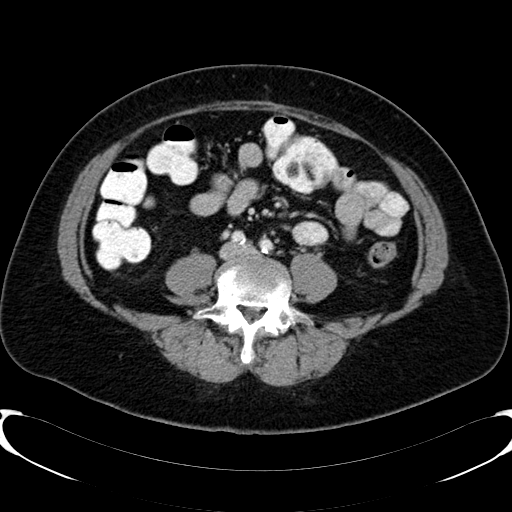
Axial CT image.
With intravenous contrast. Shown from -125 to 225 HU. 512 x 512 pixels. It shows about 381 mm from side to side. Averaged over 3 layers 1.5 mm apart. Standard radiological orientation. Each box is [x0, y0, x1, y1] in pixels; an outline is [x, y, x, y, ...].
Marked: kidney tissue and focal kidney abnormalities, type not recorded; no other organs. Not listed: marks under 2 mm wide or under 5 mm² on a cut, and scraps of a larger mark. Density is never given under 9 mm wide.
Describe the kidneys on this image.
The slice lies below the level of the kidneys, by less than 3 cm; no kidney tissue is cut.